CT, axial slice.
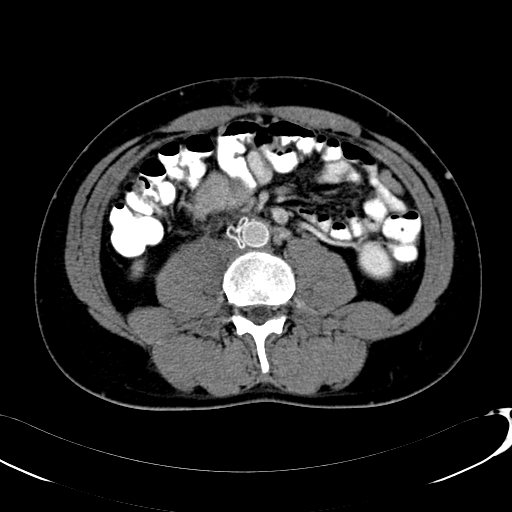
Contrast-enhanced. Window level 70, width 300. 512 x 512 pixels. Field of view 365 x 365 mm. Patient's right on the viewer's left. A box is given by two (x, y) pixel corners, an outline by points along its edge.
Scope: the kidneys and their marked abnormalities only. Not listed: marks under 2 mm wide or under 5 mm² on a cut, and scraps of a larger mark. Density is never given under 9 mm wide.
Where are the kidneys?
The right renal parenchyma is at (131, 258)-(146, 278). The left renal parenchyma is at (357, 239)-(395, 280); the slice crosses its lower third.
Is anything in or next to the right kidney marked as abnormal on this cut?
No. No focal abnormality is marked in the right kidney on this image.
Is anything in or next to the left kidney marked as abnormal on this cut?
No. No focal abnormality is marked in the left kidney on this image.